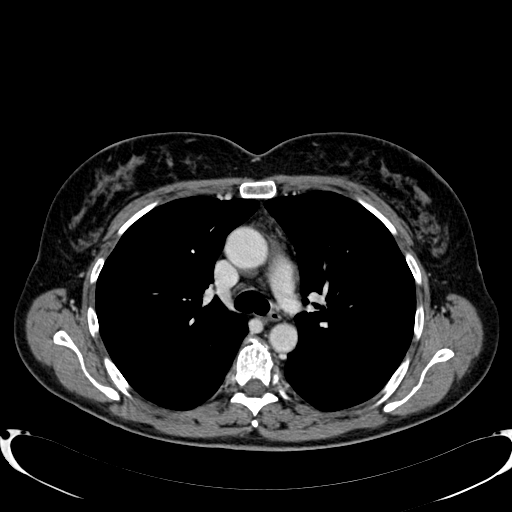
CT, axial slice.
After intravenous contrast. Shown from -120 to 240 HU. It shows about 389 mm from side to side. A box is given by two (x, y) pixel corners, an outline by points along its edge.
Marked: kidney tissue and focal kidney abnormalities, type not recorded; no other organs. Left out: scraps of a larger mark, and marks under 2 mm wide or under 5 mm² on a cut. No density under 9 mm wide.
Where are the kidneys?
This slice is about 15 cm above the level of the kidneys and shows no kidney.
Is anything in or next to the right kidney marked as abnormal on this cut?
No.
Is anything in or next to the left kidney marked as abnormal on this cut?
No.